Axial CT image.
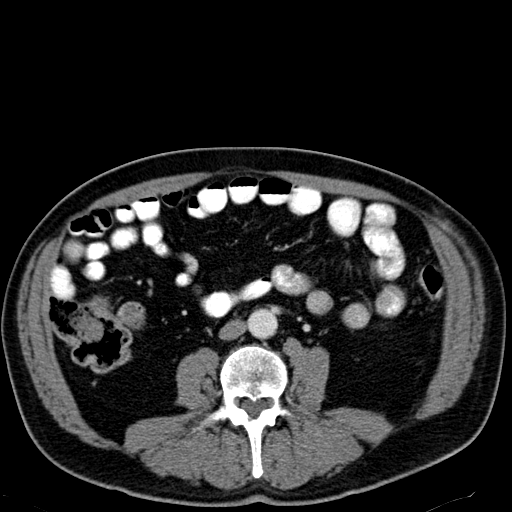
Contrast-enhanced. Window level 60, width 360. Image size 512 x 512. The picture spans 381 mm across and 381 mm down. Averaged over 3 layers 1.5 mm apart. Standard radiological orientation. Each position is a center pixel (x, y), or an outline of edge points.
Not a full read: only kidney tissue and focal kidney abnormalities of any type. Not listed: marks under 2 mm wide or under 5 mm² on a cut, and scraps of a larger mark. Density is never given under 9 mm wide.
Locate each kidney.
This slice is less than 3 cm below the level of the kidneys and shows no kidney.
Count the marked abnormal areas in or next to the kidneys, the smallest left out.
None.